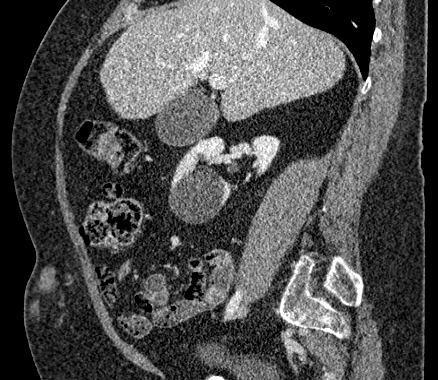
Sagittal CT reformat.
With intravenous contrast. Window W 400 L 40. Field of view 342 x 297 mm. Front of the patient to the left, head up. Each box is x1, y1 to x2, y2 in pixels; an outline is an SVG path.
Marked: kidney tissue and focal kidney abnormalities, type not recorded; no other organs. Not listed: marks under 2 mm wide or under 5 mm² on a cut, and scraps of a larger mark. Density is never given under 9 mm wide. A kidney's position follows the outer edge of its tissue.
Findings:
Right kidney tissue: in three parts, outline M211 138H220L223 140L224 145L221 150V153L214 157L216 159L199 158L196 161L194 166L193 168L194 172L180 181L171 189L172 179L176 173L177 168L188 154V152L201 142Z, x1=219 y1=178 x2=233 y2=205 and outline M264 136L273 137L278 142V147L270 164L266 168H261L259 164L257 154L255 151V141L257 138Z.
46 by 39 mm focal abnormality of the right kidney, outline M196 170H212L221 177L224 185V195L219 208L215 214L203 224H190L186 222L178 217L170 207V192L174 185Z; average density 5 HU, lower than the kidney tissue beside it (about 140 HU).